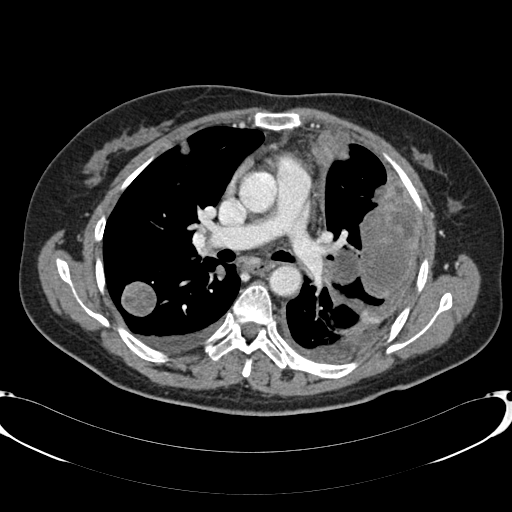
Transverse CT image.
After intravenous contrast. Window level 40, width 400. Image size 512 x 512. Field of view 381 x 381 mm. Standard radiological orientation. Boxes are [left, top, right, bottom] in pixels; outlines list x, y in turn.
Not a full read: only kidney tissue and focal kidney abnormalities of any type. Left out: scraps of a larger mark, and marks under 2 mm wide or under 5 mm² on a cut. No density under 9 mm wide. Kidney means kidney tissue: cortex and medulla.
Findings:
This slice is roughly 12 cm above the level of the kidneys and shows no kidney.